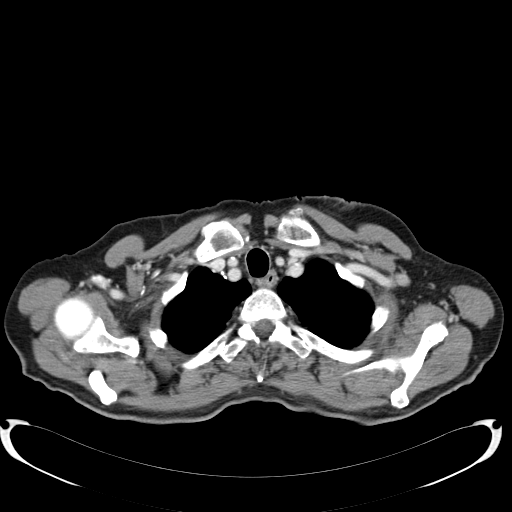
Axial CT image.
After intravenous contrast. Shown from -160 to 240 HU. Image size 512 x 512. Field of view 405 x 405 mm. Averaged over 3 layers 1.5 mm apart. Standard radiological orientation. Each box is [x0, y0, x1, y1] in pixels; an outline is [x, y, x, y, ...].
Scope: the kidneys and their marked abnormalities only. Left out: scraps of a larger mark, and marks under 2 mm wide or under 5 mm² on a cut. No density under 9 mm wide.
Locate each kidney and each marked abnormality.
The slice lies above the level of the kidney, by roughly 27 cm; no kidney tissue is cut.